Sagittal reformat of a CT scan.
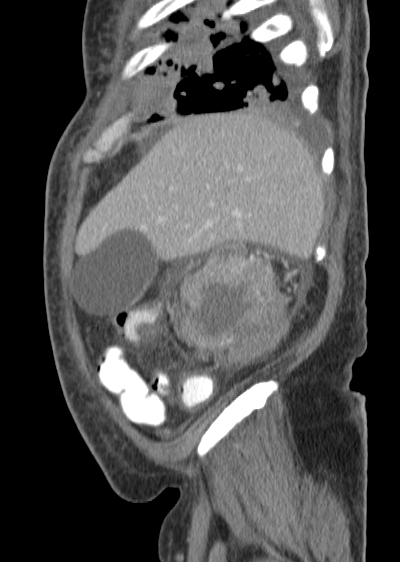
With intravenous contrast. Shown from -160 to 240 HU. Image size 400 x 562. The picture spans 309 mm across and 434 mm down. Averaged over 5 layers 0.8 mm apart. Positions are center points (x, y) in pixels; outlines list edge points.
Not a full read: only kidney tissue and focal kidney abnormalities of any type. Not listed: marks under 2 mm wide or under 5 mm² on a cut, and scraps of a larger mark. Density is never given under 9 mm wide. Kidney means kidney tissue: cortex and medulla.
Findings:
On the right, this cut meets only the focal lesion; it joins the kidney tissue on other slices.
9.8 x 9.3 cm focal lesion of the right kidney, outline (229, 241) (243, 242) (248, 250) (246, 255) (246, 257) (248, 259) (263, 259) (270, 261) (268, 263) (272, 267) (277, 277) (277, 281) (275, 283) (277, 288) (283, 292) (286, 292) (290, 299) (287, 303) (289, 309) (287, 313) (288, 321) (286, 322) (288, 326) (286, 328) (289, 332) (285, 335) (277, 347) (273, 350) (267, 351) (265, 357) (245, 362) (241, 367) (237, 368) (217, 367) (215, 365) (216, 363) (211, 360) (195, 358) (194, 356) (196, 356) (197, 355) (193, 351) (193, 349) (186, 347) (180, 341) (175, 331) (175, 327) (178, 326) (174, 324) (174, 315) (182, 309) (180, 307) (177, 307) (175, 305) (176, 303) (173, 300) (178, 298) (179, 287) (182, 285) (179, 284) (178, 281) (175, 278) (179, 278) (181, 274) (186, 274) (188, 272) (188, 270) (186, 267) (191, 264) (205, 264) (208, 256) (216, 252) (216, 249) (219, 245); average density 45 HU.